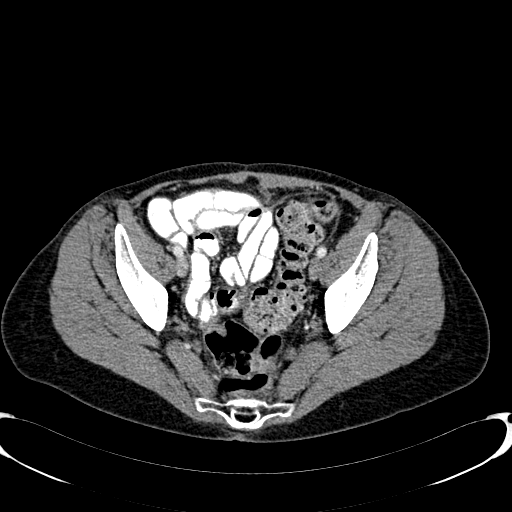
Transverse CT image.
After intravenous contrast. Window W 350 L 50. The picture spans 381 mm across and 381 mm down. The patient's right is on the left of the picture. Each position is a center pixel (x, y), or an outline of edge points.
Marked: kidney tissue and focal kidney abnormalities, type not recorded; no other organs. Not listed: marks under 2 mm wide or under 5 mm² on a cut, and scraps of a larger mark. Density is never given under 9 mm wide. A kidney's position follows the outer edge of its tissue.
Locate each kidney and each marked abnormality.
The slice lies below the level of the kidneys, by roughly 13 cm; no kidney tissue is cut.